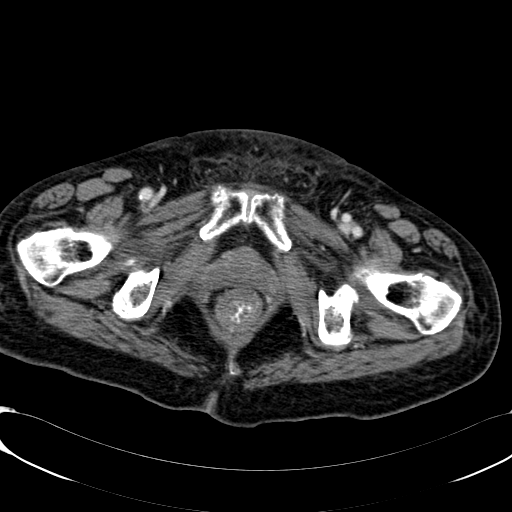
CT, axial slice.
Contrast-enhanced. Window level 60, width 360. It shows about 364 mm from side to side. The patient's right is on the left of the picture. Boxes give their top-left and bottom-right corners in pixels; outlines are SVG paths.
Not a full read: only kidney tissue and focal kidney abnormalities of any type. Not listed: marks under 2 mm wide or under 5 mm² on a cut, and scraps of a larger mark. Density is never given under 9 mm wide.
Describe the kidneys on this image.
This slice is roughly 18 cm below the level of the kidneys and shows no kidney.